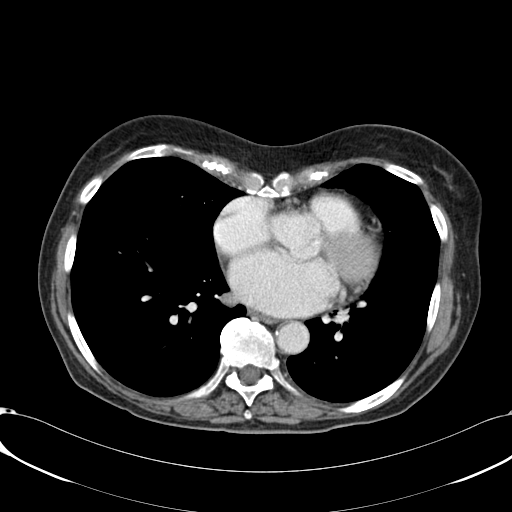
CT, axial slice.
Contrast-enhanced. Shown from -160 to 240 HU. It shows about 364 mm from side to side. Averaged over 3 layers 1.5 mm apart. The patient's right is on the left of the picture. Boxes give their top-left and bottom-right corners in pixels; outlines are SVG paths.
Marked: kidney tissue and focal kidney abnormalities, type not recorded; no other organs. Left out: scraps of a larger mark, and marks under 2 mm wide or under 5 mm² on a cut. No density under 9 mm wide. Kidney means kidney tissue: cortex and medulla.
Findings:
No kidney is on this slice, which lies about 12 cm above the level of the kidneys.